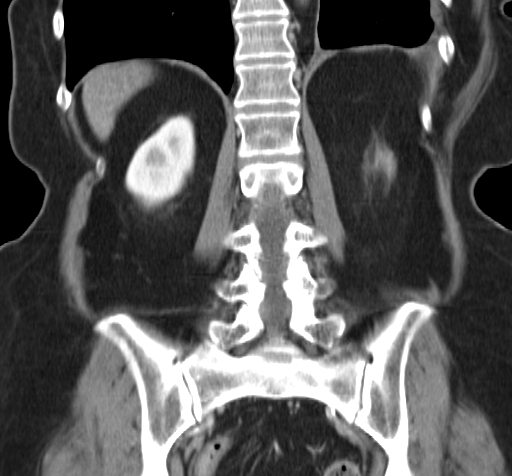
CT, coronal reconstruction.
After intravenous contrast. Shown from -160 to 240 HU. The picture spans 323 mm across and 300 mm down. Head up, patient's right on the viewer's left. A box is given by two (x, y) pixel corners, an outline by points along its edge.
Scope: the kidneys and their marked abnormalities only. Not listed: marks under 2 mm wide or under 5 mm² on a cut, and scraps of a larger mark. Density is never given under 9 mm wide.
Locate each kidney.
Right kidney (125, 116)-(195, 204). No left kidney on this image.
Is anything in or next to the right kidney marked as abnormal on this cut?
No. No focal abnormality is marked in the right kidney on this image.
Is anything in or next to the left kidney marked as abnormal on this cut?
No.